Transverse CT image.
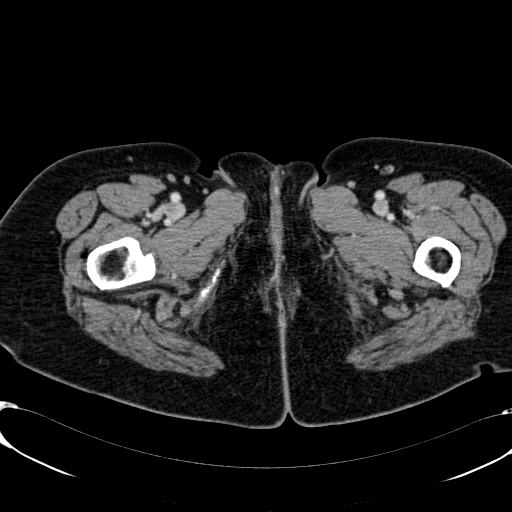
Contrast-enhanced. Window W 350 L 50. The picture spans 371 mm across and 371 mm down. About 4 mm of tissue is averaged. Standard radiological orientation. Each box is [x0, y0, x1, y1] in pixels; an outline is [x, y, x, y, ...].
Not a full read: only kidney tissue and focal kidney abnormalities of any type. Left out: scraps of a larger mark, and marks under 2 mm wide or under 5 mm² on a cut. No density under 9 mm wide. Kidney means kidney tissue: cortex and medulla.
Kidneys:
No kidney is on this slice, which lies about 23 cm below the level of the kidneys.